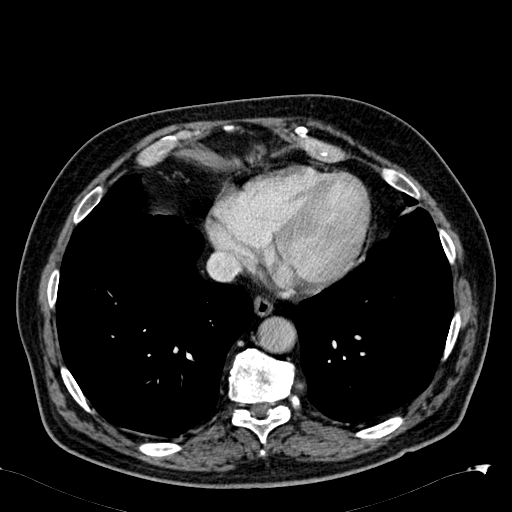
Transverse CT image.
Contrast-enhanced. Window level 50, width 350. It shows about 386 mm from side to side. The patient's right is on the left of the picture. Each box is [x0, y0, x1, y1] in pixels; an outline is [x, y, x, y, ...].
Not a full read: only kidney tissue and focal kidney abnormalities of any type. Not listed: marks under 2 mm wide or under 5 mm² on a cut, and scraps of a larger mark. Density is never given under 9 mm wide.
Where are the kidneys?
The slice lies above the level of the kidney, by roughly 10 cm; no kidney tissue is cut.
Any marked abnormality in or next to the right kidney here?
No.
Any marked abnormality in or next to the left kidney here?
No.